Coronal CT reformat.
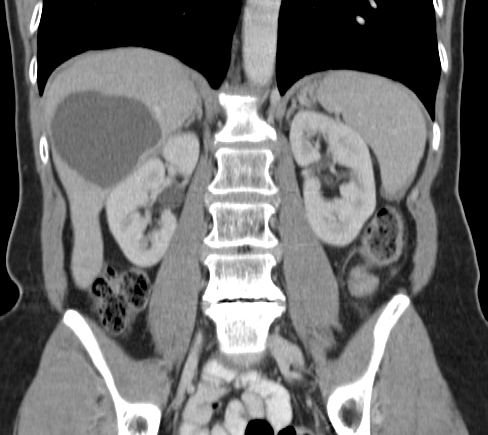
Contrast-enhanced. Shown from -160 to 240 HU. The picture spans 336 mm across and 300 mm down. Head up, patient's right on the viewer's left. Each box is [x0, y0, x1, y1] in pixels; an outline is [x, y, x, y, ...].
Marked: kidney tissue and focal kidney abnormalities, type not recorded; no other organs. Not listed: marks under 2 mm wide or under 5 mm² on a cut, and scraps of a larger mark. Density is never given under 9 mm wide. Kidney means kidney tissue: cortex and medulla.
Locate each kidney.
Right kidney tissue: in two parts, outline [154, 159, 159, 159, 163, 163, 166, 182, 160, 194, 153, 194, 149, 196, 147, 198, 148, 202, 145, 202, 138, 209, 139, 212, 142, 215, 147, 211, 150, 212, 151, 221, 148, 224, 144, 232, 144, 234, 149, 240, 151, 240, 153, 238, 156, 229, 159, 227, 159, 221, 163, 211, 170, 211, 172, 213, 176, 220, 176, 227, 172, 237, 170, 238, 168, 248, 161, 258, 154, 265, 147, 268, 140, 268, 127, 258, 121, 249, 121, 246, 118, 243, 117, 239, 112, 234, 112, 230, 108, 220, 107, 205, 108, 200, 113, 195, 119, 185, 127, 182, 146, 163] and outline [186, 135, 191, 135, 197, 138, 199, 144, 199, 156, 192, 172, 190, 174, 182, 176, 183, 174, 176, 169, 175, 166, 167, 161, 164, 156, 166, 151, 165, 148, 173, 140, 178, 137]. Left kidney tissue: [288, 109, 378, 248].
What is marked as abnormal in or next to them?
No focal abnormality is marked in either kidney on this image.